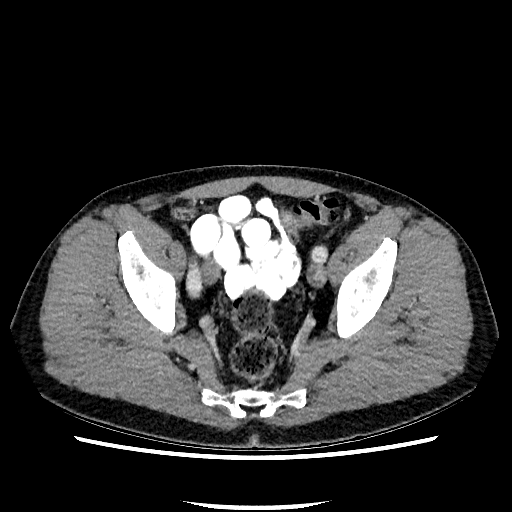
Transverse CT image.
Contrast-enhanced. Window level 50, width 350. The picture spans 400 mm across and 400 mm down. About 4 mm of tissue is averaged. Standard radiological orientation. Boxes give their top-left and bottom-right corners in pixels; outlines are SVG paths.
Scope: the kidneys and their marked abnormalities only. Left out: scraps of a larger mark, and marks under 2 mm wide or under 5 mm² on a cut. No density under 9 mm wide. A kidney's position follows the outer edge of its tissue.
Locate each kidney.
This slice is roughly 15 cm below the level of the kidneys and shows no kidney.
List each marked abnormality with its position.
None.